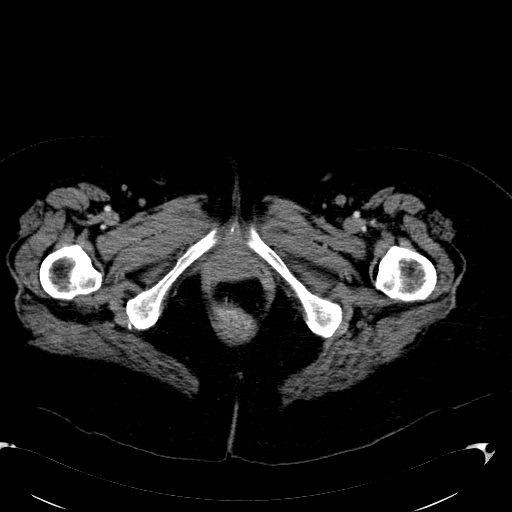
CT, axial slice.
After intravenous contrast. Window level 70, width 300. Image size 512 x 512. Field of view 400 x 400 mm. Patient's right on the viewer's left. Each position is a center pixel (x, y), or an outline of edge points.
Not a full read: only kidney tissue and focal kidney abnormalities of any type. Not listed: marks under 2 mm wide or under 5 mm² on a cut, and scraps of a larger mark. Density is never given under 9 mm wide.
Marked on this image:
The slice lies below the level of the kidneys, by about 23 cm; no kidney tissue is cut.